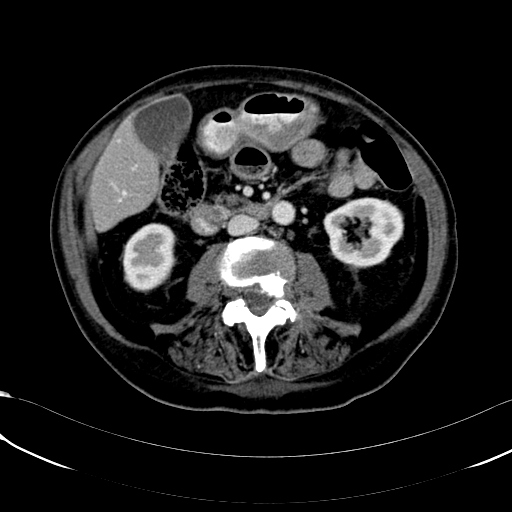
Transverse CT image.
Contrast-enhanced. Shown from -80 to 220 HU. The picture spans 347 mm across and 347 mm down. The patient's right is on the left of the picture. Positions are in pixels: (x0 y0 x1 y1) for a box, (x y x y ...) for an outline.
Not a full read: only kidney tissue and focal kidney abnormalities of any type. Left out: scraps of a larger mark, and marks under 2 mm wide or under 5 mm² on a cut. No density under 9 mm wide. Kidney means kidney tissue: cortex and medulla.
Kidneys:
The right renal parenchyma is at (121 222 178 293); the slice crosses its lower pole. Left kidney (323 196 405 269).
No focal lesion is recorded in either kidney on this cut.